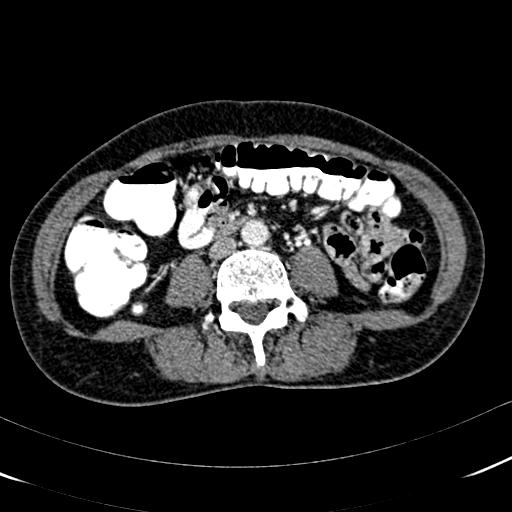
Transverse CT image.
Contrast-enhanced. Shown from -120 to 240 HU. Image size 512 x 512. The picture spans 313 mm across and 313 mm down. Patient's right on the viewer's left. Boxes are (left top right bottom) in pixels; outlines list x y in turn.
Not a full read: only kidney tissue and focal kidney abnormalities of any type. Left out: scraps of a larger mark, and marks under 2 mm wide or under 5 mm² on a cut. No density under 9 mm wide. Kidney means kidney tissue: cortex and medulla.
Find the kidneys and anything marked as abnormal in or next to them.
No kidney is on this slice, which lies less than 3 cm below the level of the kidneys.